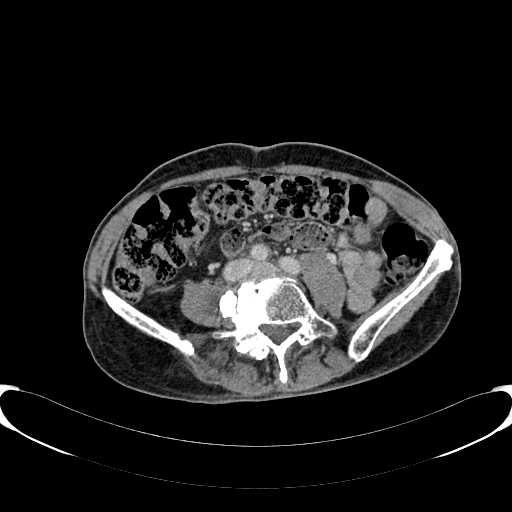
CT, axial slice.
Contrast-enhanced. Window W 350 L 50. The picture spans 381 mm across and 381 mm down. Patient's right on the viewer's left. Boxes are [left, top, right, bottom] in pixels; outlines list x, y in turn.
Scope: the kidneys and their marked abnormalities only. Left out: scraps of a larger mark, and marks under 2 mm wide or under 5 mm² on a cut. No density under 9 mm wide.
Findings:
The slice lies below the level of the kidneys, by less than 3 cm; no kidney tissue is cut.